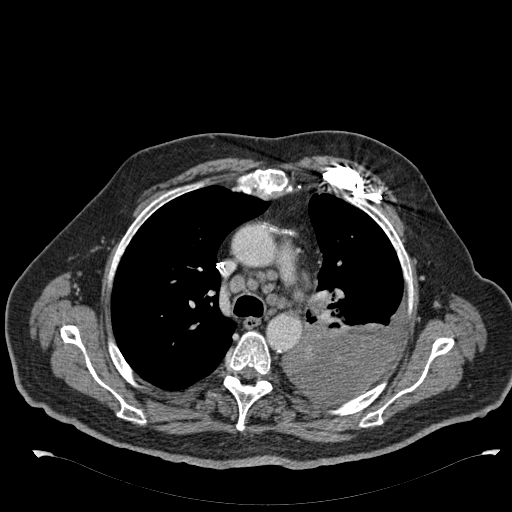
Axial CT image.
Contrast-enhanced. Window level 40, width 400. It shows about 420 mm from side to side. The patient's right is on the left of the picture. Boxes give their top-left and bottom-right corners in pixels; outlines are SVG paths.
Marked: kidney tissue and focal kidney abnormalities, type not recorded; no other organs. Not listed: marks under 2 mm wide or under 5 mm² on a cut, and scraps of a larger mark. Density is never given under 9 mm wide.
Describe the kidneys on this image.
The slice lies above the level of the kidneys, by about 19 cm; no kidney tissue is cut.